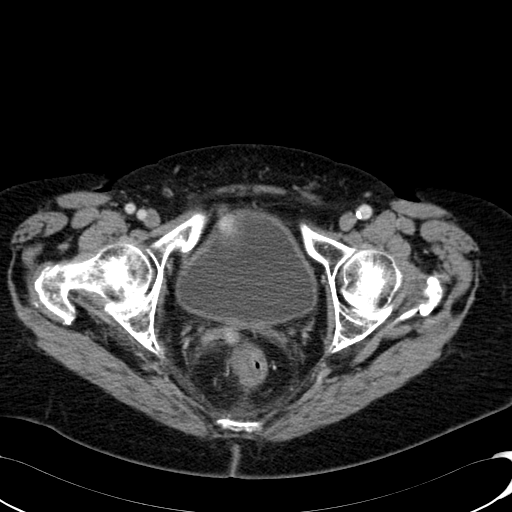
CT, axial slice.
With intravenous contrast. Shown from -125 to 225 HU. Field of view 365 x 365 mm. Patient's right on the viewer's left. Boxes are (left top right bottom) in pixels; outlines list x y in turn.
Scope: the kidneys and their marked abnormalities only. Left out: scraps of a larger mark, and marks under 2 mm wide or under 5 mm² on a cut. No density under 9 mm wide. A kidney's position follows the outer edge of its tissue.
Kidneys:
No kidney is on this slice, which lies roughly 14 cm below the level of the kidneys.